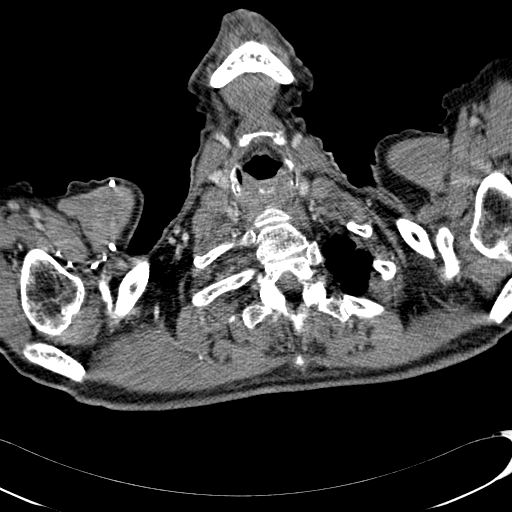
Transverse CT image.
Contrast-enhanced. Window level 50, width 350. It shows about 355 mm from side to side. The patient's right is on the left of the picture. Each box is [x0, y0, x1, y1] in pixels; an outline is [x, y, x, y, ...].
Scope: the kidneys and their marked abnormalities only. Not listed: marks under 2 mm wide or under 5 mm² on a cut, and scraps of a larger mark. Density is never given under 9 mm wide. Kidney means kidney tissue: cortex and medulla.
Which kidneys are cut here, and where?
The slice lies above the level of the kidneys, by roughly 26 cm; no kidney tissue is cut.
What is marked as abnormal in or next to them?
None.